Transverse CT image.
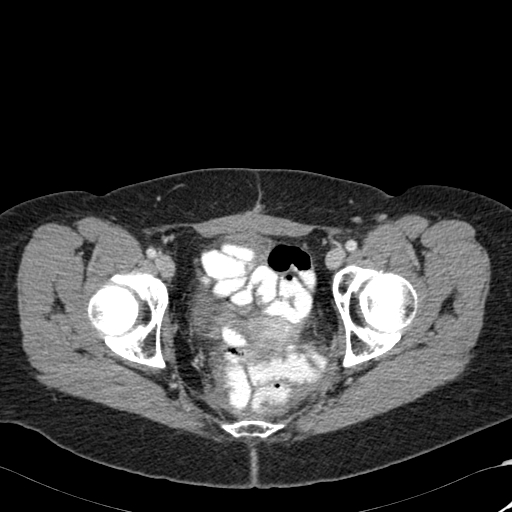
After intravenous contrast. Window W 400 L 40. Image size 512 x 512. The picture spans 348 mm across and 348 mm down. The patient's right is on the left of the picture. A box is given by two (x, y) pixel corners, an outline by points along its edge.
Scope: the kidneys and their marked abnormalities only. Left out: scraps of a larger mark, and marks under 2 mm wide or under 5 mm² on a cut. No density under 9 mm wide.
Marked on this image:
No kidney is on this slice, which lies about 12 cm below the level of the kidneys.